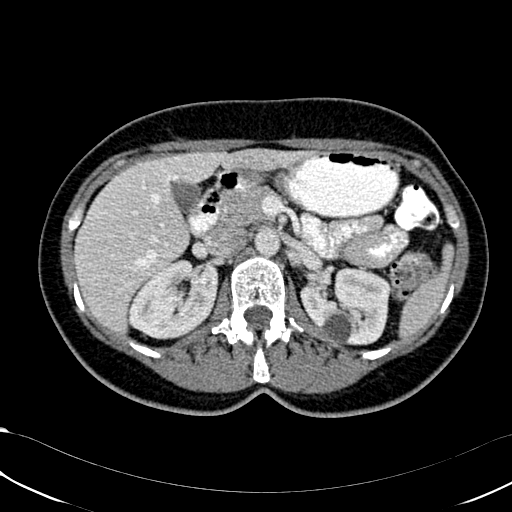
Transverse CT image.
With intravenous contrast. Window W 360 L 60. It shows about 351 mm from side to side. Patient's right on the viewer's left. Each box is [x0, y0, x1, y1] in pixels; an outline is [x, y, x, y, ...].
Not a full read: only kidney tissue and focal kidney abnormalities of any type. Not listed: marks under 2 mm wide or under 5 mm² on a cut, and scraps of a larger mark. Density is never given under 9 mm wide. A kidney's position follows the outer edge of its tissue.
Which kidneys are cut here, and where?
The right renal parenchyma is at [128, 259, 219, 342]; the slice crosses its mid portion. Left kidney tissue: outline [347, 268, 350, 268, 351, 270, 362, 270, 366, 273, 375, 274, 376, 276, 381, 277, 383, 280, 385, 280, 390, 288, 387, 306, 387, 321, 385, 322, 384, 331, 382, 332, 381, 337, 371, 344, 364, 344, 363, 346, 346, 344, 346, 341, 351, 335, 352, 326, 348, 318, 343, 314, 333, 314, 329, 316, 325, 320, 322, 328, 317, 324, 315, 324, 306, 314, 305, 309, 302, 305, 302, 300, 300, 299, 300, 290, 303, 286, 309, 284, 310, 286, 314, 287, 323, 298, 327, 299, 328, 302, 333, 302, 335, 307, 339, 311, 340, 311, 343, 308, 343, 307, 341, 306, 340, 301, 335, 296, 335, 276, 337, 275, 338, 271, 346, 270]; the slice crosses its mid portion.
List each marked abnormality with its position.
22 x 18 mm lesion of the left kidney, posteromedial part, at [322, 313, 353, 344]; average density 10 HU, close to water in density, lower than the kidney tissue beside it (about 145 HU).
The right kidney shows no marked lesion here.